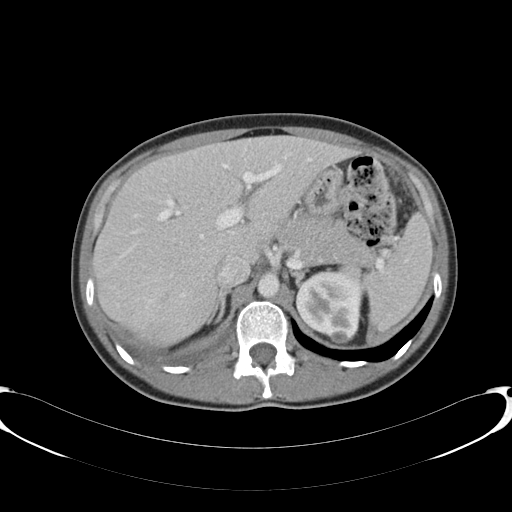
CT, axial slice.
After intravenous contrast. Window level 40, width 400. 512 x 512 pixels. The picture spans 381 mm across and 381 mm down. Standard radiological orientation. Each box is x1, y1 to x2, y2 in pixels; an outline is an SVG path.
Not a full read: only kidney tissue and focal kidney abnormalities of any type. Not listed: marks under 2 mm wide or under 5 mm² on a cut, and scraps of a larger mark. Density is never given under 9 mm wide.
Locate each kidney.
The right kidney is not seen on this cut. Left kidney tissue: outline M323 272L340 273L349 276L361 291L358 328L353 338L348 337L342 331H337L332 337L327 334L316 331L302 319L298 311L296 306V297L300 289L311 277Z.
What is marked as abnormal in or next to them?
Lesion of the left kidney, 1.3 x 1.0 cm, at x1=330 y1=330 x2=350 y2=344; about 35 HU inside, lower than the kidney tissue beside it (about 135 HU).
Left renal lesion, at x1=365 y1=325 x2=392 y2=346; seen only at its margin on this cut.